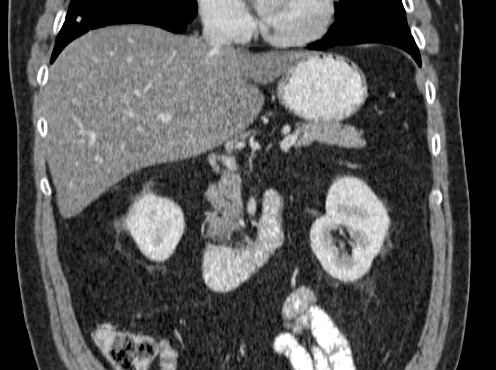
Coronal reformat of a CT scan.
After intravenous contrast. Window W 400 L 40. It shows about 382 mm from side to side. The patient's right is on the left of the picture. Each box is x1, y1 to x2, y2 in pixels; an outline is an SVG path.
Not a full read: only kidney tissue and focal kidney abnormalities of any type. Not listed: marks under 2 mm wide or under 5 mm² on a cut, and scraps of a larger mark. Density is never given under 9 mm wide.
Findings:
Right kidney tissue: outline M150 193L162 195L166 199H171L183 211L185 230L173 255H171L164 261H152L145 257L130 235L129 227L126 224L128 211L133 210L139 199H141L144 195H148Z. Left kidney tissue: outline M337 179H361L371 189L382 205L385 211V215L389 222V229L382 241L381 246L376 252L369 266L368 272L354 281H342L326 271L313 251L310 240V232L313 224L319 218H323L326 213L328 196L327 195L330 190V187Z.
No focal abnormality is marked in the left kidney on this image.